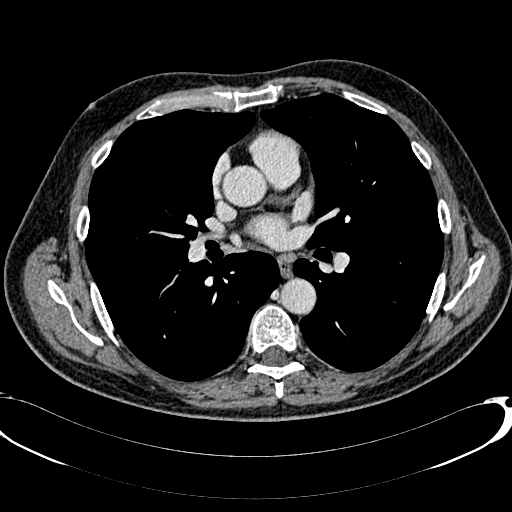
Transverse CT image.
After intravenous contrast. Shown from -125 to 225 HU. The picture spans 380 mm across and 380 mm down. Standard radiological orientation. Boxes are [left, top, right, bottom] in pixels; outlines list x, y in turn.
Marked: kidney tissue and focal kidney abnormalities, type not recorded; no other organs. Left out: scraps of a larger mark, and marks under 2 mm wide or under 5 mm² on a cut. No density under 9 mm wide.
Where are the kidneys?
The slice lies above the level of the kidneys, by roughly 12 cm; no kidney tissue is cut.
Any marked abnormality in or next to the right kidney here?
No.
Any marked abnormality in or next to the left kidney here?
No.